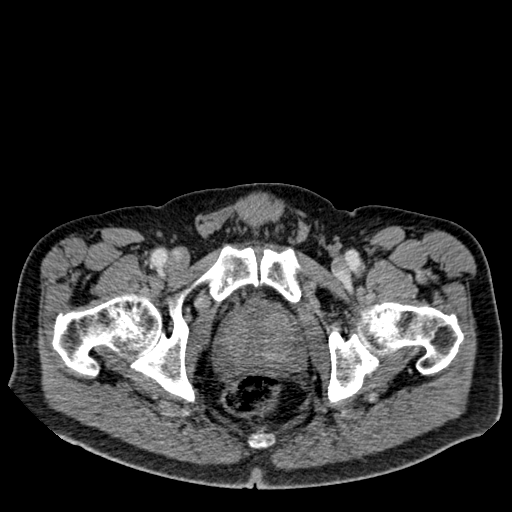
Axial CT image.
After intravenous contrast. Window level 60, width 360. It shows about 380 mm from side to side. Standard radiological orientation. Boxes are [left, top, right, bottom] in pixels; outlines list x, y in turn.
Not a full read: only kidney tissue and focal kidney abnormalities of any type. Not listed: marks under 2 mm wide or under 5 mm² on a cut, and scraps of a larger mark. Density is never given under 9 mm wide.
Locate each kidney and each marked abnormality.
This slice is about 18 cm below the level of the kidney and shows no kidney.